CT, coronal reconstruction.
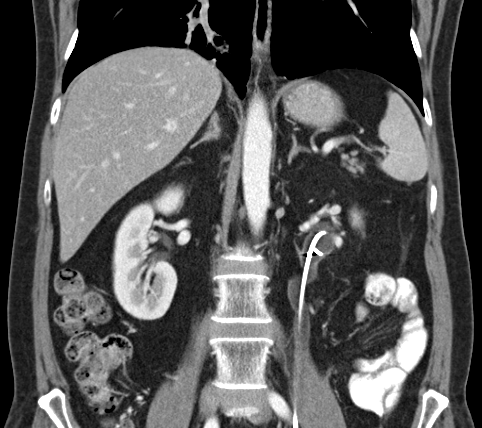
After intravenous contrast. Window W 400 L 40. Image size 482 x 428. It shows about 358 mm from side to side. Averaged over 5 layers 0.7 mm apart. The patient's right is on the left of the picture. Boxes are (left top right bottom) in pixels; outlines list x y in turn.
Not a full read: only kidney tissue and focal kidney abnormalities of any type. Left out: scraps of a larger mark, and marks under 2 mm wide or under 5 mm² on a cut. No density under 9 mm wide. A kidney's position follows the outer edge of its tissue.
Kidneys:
Right kidney (112 187 183 322). The left renal parenchyma is at (348 210 363 228).
No lesion is recorded in either kidney on this cut.